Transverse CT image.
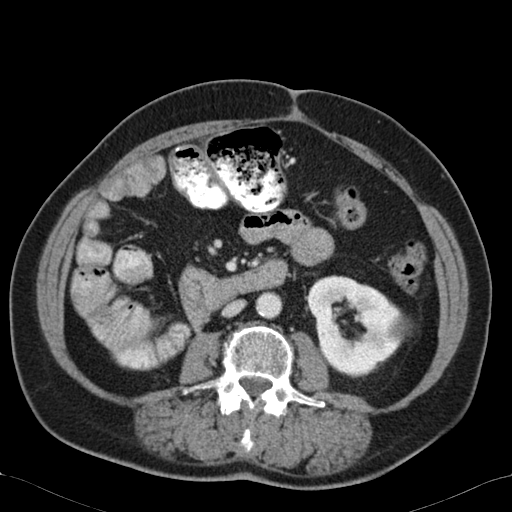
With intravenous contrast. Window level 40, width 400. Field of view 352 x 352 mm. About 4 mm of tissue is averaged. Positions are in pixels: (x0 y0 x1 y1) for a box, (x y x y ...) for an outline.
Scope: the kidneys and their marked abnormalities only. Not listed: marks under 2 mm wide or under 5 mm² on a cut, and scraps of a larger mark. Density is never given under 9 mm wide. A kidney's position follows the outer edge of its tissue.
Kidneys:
The right kidney is absent. Left kidney tissue: outline (330 276 348 277 366 287 370 287 382 294 400 311 403 312 398 317 390 333 399 341 399 346 389 357 379 362 374 368 366 373 348 374 340 371 330 362 319 344 316 327 316 317 308 304 308 297 310 291 316 283).
19 mm lesion of the left kidney, lateral part, at (389 313 414 343); mean about 15 HU, lower than the kidney tissue beside it (about 160 HU).